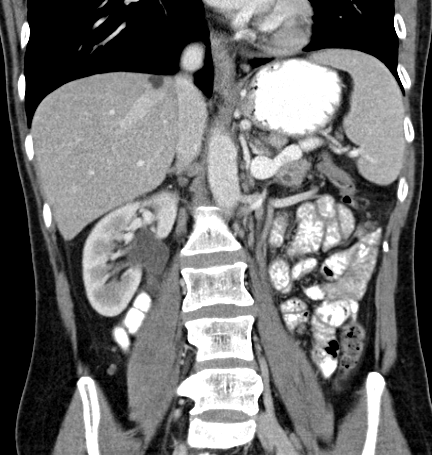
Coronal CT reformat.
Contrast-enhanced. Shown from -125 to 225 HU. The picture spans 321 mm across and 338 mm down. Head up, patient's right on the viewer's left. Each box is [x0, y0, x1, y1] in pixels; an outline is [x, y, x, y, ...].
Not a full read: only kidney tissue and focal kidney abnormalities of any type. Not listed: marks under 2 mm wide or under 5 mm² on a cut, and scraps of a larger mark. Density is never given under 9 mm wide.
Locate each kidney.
Right kidney tissue: outline [162, 191, 174, 194, 176, 198, 176, 215, 171, 229, 165, 237, 158, 237, 156, 233, 158, 219, 156, 217, 157, 212, 155, 209, 152, 207, 144, 207, 136, 211, 128, 224, 131, 229, 126, 230, 123, 233, 120, 240, 114, 244, 108, 263, 110, 266, 110, 281, 113, 279, 118, 279, 127, 269, 139, 266, 141, 270, 140, 283, 125, 309, 120, 314, 113, 317, 104, 316, 93, 307, 87, 297, 83, 277, 83, 252, 87, 238, 94, 226, 106, 214, 124, 204, 133, 201, 143, 202]. No left kidney on this image.
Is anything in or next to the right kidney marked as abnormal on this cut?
No. No focal abnormality is recorded in the right kidney on this cut.
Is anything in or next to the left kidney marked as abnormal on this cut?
No.